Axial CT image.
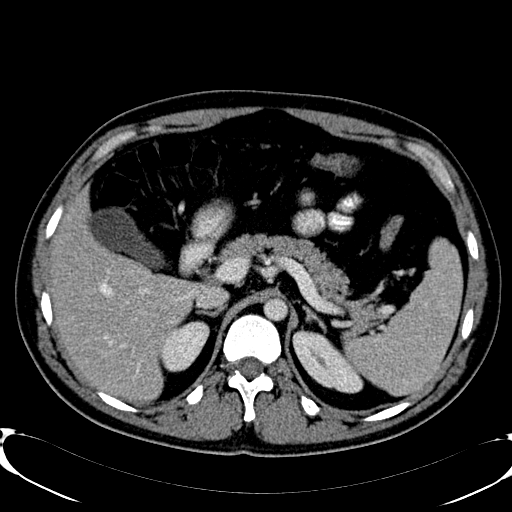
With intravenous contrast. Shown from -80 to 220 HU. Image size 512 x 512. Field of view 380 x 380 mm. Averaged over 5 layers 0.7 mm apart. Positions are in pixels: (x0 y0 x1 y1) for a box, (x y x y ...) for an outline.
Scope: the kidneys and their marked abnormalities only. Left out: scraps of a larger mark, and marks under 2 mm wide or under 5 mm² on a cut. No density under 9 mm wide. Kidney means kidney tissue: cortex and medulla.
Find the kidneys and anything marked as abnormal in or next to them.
Right kidney tissue: outline (194 322 203 323 209 330 208 338 205 344 203 345 201 352 198 354 195 360 185 368 168 368 166 361 164 360 163 352 164 345 166 344 168 338 175 330 181 329 182 327 188 325 189 323), at the level of its upper third. Left kidney tissue: outline (298 333 313 333 321 335 322 337 326 338 326 340 344 357 346 363 352 369 354 374 360 379 361 388 355 393 341 392 337 389 326 387 325 385 318 383 313 377 311 377 309 373 306 371 305 367 299 361 297 354 295 353 293 346 293 336), cut through its upper third.
No focal lesion is recorded in either kidney on this cut.